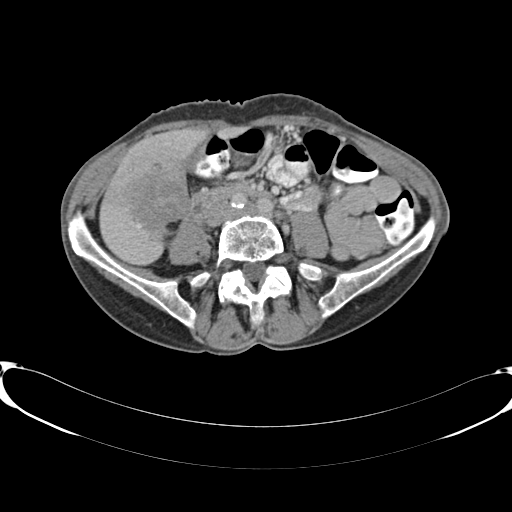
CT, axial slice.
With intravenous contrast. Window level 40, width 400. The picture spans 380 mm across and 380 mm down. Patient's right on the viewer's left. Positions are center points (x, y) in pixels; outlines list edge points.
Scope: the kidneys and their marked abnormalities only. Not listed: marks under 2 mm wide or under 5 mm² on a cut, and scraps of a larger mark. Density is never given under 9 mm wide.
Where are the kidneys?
The slice lies below the level of the kidneys, by less than 3 cm; no kidney tissue is cut.
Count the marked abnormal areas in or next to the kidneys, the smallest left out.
None.